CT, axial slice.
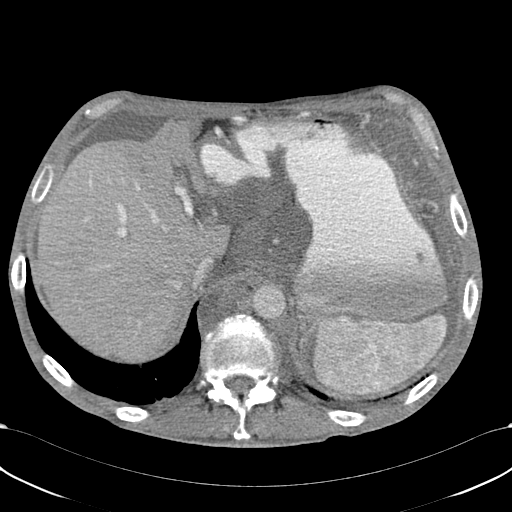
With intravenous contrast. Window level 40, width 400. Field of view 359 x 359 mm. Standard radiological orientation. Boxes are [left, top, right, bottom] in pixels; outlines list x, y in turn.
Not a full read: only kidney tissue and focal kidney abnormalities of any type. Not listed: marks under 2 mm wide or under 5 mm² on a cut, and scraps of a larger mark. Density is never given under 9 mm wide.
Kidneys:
The slice lies above the level of the kidney, by roughly 4 cm; no kidney tissue is cut.